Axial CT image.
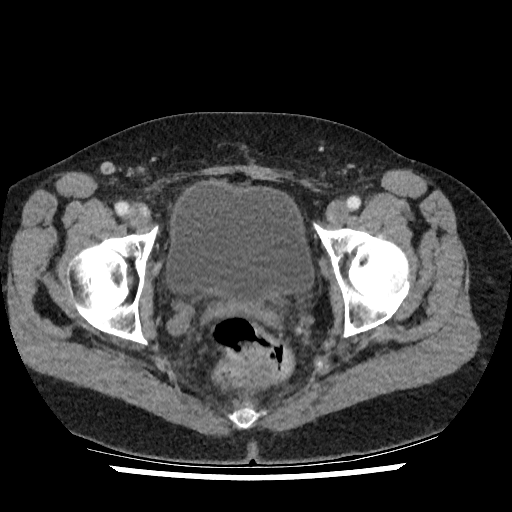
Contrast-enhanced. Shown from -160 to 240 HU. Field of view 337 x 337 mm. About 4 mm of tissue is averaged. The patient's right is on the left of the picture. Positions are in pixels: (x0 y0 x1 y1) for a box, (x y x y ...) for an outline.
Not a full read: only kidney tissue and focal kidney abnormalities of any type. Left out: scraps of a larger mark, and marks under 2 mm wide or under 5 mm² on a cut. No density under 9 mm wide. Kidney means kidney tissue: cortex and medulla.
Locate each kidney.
The slice lies below the level of the kidneys, by about 16 cm; no kidney tissue is cut.
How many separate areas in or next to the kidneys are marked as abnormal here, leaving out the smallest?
None.